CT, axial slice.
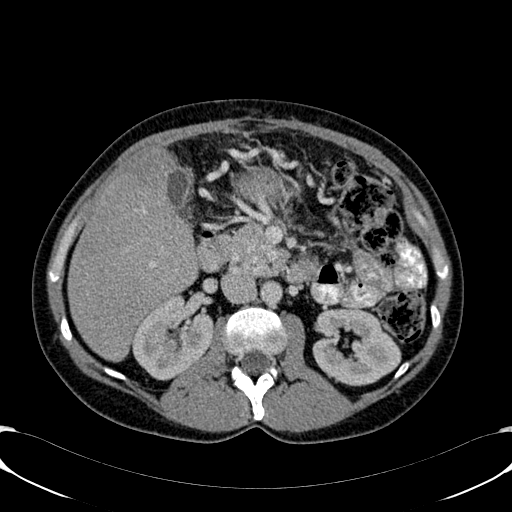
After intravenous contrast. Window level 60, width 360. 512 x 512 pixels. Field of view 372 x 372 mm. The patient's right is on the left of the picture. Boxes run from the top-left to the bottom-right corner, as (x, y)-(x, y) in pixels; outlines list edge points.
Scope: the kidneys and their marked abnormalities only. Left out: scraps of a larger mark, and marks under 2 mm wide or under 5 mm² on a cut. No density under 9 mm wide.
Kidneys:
The right renal parenchyma is at (131, 295)-(215, 382). Left kidney (311, 307)-(403, 388).
No focal abnormality is marked in either kidney on this image.